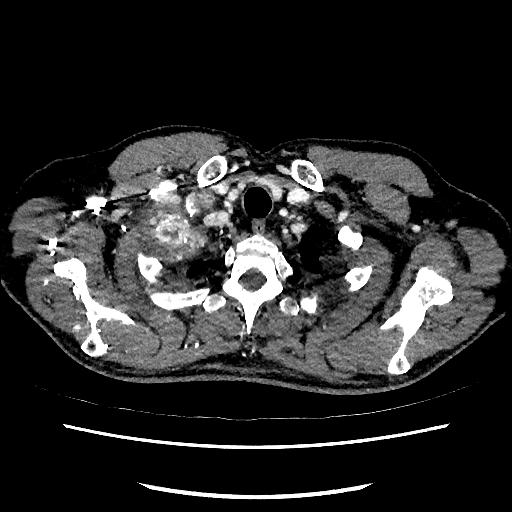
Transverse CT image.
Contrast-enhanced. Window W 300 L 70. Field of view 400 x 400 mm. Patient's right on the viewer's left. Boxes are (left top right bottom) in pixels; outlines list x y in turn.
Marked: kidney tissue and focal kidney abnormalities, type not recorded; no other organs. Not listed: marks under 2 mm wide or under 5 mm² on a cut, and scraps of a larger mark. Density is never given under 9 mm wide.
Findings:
This slice is about 23 cm above the level of the kidneys and shows no kidney.